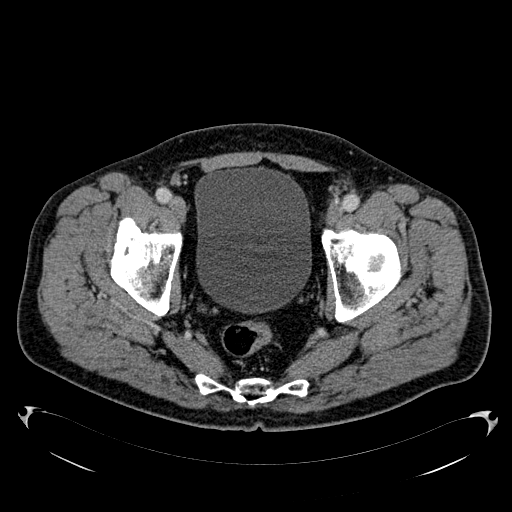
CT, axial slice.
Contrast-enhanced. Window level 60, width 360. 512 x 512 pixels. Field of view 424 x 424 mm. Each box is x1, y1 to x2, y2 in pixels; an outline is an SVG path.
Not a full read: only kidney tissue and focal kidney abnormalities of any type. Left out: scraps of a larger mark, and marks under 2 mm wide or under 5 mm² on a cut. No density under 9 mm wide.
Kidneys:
The slice lies below the level of the kidney, by about 15 cm; no kidney tissue is cut.